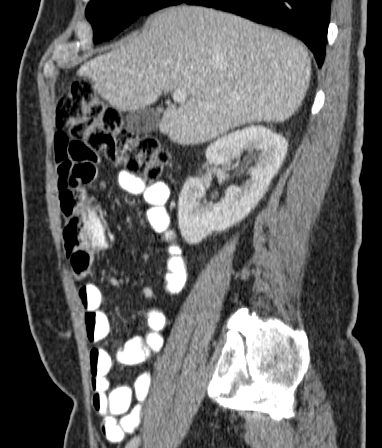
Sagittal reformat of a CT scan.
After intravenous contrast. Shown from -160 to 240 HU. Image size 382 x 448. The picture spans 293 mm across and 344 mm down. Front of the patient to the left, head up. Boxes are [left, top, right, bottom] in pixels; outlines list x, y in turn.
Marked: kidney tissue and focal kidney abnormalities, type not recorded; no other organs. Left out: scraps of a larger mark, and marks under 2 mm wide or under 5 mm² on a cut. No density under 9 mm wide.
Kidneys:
Right kidney [176, 123, 289, 246].
The right kidney shows no marked focal lesion here.